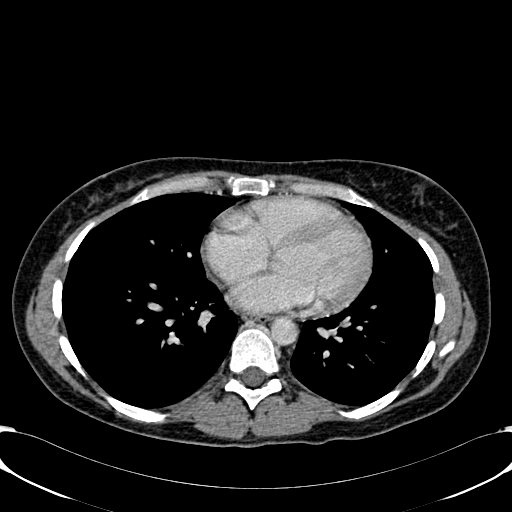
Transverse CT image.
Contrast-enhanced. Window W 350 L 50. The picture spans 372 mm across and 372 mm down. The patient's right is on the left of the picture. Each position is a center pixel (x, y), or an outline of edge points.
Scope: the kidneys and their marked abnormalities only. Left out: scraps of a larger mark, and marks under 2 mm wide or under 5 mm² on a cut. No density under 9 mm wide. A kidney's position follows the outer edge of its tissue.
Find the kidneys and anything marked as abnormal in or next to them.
No kidney is on this slice, which lies about 7 cm above the level of the kidneys.